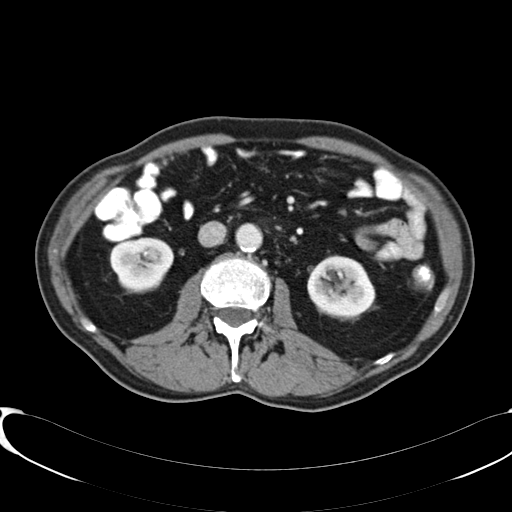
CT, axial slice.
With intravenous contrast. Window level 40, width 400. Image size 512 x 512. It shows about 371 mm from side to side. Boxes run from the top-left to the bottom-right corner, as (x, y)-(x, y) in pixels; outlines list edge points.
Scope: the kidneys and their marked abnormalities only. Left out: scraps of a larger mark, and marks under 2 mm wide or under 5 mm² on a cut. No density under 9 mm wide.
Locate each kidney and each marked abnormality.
Right kidney tissue: outline (140, 238) (157, 239) (166, 243) (173, 251) (174, 259) (173, 264) (168, 269) (166, 275) (161, 280) (159, 286) (153, 288) (152, 290) (132, 291) (128, 290) (120, 283) (119, 276) (111, 266) (111, 251) (119, 244) (122, 244) (124, 242) (136, 241), at the level of its lower pole. Left kidney tissue: outline (328, 257) (345, 257) (353, 259) (358, 264) (362, 265) (363, 268) (366, 270) (368, 279) (373, 284) (375, 298) (373, 305) (362, 315) (356, 317) (338, 317) (328, 315) (327, 313) (323, 312) (312, 301) (311, 296) (309, 295) (309, 292) (307, 290) (307, 282) (309, 281) (309, 277) (311, 276) (312, 270) (320, 262).
No focal abnormality is marked in either kidney on this image.